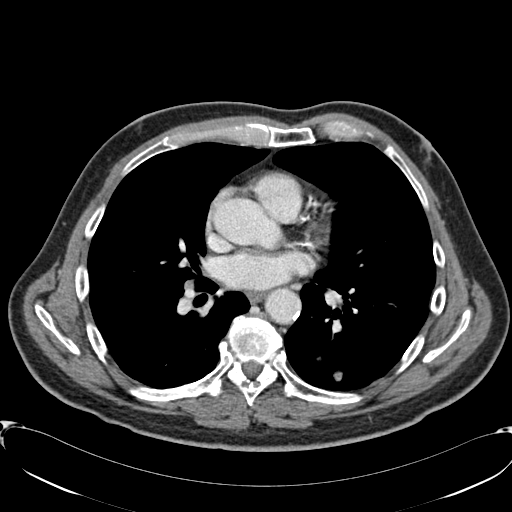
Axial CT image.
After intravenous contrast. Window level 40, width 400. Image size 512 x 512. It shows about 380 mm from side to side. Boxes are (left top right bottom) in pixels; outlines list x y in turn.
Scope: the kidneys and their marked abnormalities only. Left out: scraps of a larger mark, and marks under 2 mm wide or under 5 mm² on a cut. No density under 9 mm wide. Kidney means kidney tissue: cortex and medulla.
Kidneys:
The slice lies above the level of the kidney, by about 12 cm; no kidney tissue is cut.